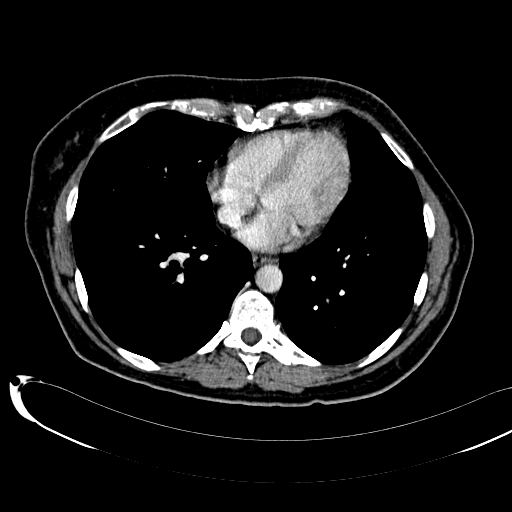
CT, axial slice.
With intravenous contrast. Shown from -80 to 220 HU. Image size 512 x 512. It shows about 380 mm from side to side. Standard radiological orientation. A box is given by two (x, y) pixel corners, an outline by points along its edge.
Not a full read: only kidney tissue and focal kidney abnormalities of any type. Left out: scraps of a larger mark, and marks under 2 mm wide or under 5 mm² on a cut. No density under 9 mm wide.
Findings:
The slice lies above the level of the kidneys, by about 8 cm; no kidney tissue is cut.